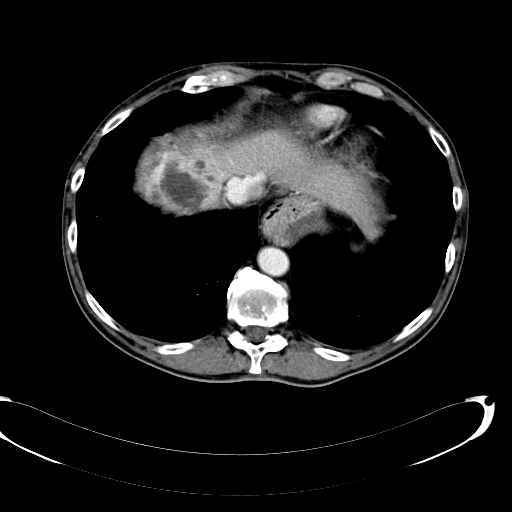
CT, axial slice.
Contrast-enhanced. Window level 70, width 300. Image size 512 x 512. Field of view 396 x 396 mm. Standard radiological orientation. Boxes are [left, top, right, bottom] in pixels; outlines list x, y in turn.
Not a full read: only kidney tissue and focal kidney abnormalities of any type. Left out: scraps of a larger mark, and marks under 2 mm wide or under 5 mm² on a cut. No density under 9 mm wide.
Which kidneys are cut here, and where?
This slice is about 3 cm above the level of the kidney and shows no kidney.
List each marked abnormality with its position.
None.